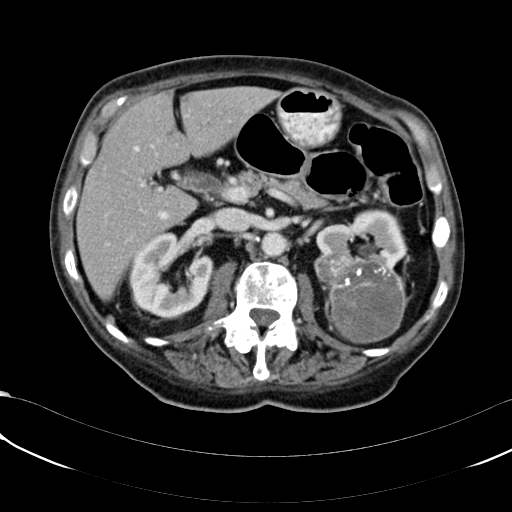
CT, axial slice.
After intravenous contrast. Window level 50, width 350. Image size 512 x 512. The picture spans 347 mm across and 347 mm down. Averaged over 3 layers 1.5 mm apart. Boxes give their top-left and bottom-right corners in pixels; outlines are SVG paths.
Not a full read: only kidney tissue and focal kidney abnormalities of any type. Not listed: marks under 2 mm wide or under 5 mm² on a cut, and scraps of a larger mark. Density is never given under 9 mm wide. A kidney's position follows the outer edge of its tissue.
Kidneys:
Right kidney tissue: x1=128 y1=231 x2=214 y2=319, at the level of its interpolar region. Left kidney tissue: outline M367 211H383L392 215L401 228L406 249L403 257L392 270L384 264L368 258L370 254H377L380 250L376 246L373 237L370 235H360L352 239L353 240L350 242L349 245V251L352 255L351 256L339 253L323 254L320 248H318L317 237L318 234L323 230L330 226L337 225L352 226L357 215Z.
Lesion of the left kidney, 73 by 56 mm, outline M328 253L347 254L355 259L361 260H377L389 267L400 278L405 290V311L401 324L397 330L388 337L380 339L375 342L355 343L350 342L333 326L331 322V289L328 284L323 283L319 280L314 268L315 259L323 254Z; average density 50 HU, hypodense to the adjacent parenchyma (90 HU), partly over 300 HU.
The right kidney shows no marked lesion here.